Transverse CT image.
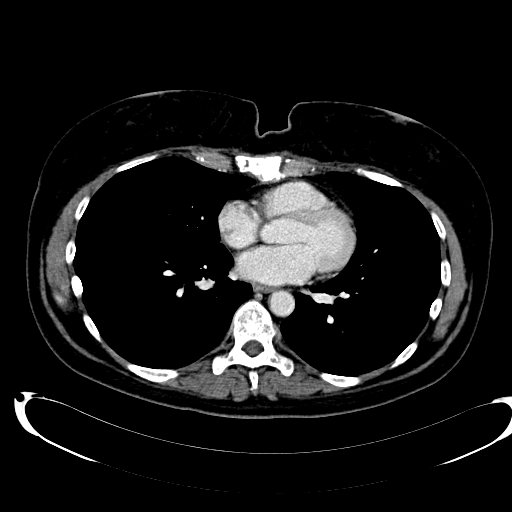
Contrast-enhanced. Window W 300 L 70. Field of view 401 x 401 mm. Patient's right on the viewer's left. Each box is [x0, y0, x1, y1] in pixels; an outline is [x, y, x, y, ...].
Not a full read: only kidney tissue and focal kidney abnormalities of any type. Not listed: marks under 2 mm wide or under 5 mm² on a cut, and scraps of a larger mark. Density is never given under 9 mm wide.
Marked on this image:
The slice lies above the level of the kidneys, by about 11 cm; no kidney tissue is cut.